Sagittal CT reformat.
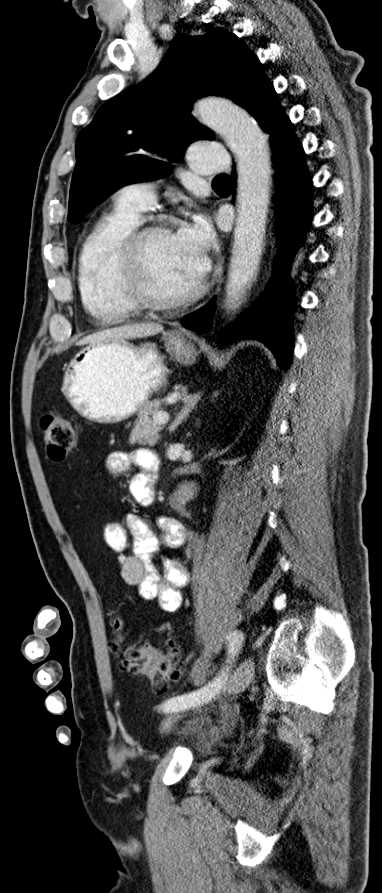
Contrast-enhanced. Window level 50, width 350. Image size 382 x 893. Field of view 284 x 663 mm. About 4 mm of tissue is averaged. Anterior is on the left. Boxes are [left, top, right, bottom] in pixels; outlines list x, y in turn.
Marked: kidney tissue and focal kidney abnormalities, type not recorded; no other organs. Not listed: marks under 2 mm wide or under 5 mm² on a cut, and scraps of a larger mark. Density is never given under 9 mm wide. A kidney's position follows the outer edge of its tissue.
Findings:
On the left, this cut meets only the focal abnormality; it joins the kidney tissue on other slices.
18 mm focal abnormality of the left kidney, middle third, outline [234, 464, 242, 465, 249, 472, 246, 479, 246, 482, 238, 487, 231, 486, 226, 481, 225, 478, 226, 469].